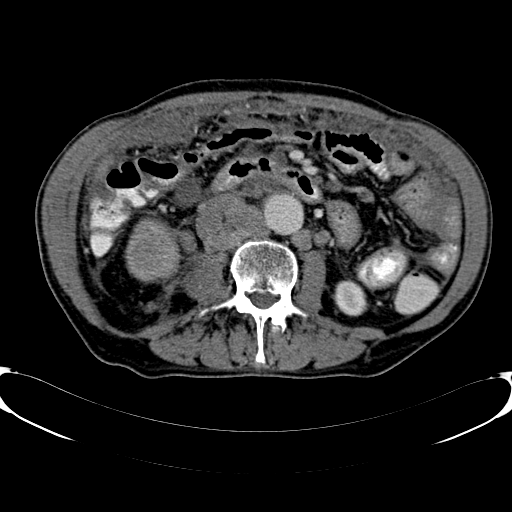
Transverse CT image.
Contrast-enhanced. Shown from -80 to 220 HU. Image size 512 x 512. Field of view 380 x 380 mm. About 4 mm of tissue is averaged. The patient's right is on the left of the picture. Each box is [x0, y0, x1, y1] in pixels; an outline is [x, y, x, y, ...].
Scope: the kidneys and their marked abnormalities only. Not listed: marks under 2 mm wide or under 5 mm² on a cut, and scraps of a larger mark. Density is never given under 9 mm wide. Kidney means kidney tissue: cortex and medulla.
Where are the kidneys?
Right kidney tissue: [125, 215, 183, 283]. The left renal parenchyma is at [332, 278, 370, 319]; the slice crosses its lower pole.
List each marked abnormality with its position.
No focal abnormality is marked in the right kidney on this image.